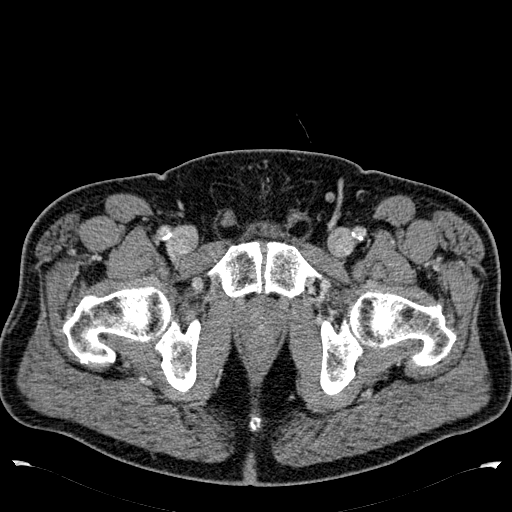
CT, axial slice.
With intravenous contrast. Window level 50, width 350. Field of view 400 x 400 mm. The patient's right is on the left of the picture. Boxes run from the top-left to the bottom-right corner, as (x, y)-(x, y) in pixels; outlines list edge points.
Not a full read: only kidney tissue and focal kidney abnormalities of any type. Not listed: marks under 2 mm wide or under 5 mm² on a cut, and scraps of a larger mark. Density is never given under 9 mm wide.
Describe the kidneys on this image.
The slice lies below the level of the kidneys, by roughly 20 cm; no kidney tissue is cut.